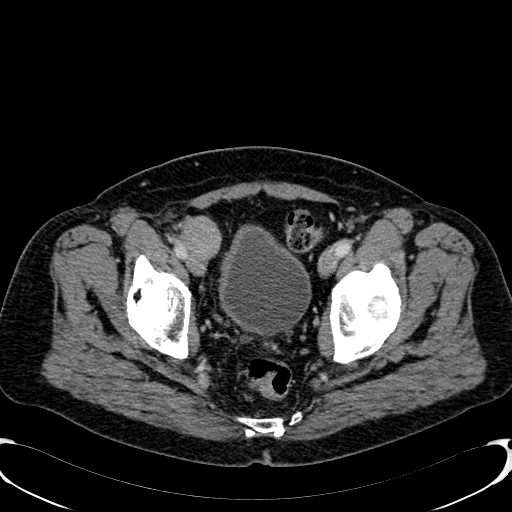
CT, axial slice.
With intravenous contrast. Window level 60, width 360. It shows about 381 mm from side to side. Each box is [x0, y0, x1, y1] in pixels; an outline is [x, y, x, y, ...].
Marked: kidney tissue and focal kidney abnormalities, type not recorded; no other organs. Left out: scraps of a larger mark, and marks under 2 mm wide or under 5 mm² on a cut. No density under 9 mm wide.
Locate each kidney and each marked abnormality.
This slice is about 15 cm below the level of the kidneys and shows no kidney.